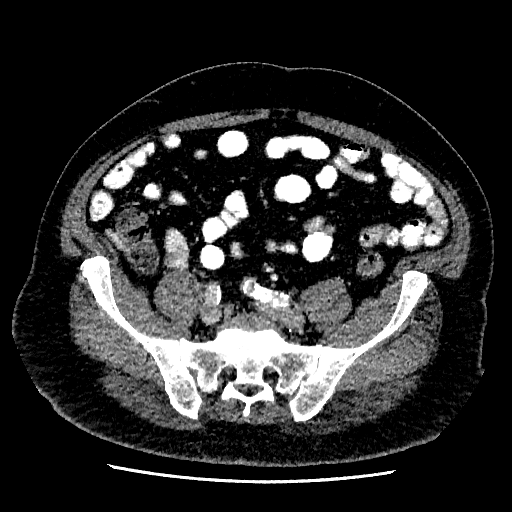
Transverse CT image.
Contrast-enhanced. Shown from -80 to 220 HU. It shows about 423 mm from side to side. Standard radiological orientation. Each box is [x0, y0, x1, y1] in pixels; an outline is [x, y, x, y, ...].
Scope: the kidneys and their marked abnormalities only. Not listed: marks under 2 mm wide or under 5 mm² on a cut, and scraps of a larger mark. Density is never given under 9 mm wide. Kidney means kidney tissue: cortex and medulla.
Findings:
The slice lies below the level of the kidneys, by about 4 cm; no kidney tissue is cut.